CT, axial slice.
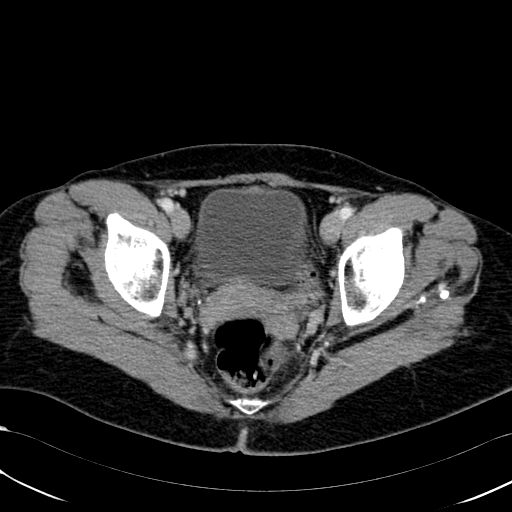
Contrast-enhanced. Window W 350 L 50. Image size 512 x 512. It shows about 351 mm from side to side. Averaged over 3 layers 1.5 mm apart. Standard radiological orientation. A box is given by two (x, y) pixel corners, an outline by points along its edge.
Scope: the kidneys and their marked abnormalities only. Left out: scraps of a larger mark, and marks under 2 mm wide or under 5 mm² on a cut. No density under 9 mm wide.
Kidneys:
No kidney is on this slice, which lies roughly 15 cm below the level of the kidneys.